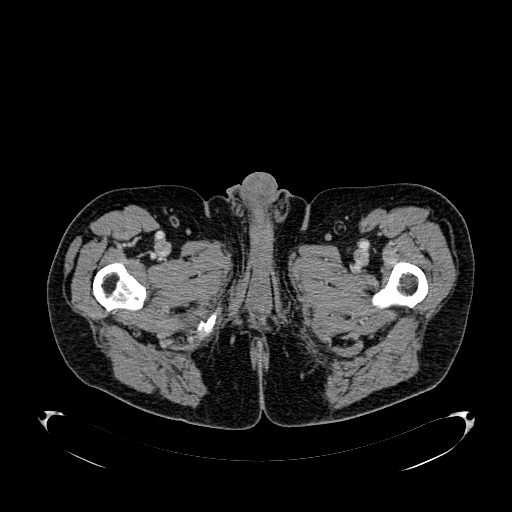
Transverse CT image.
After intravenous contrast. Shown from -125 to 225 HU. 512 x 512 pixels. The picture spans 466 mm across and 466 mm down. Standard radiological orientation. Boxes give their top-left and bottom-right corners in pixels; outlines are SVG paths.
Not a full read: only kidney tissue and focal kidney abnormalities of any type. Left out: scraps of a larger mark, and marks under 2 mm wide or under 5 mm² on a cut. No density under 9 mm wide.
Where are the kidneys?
No kidney is on this slice, which lies roughly 28 cm below the level of the kidneys.
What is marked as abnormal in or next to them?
None.